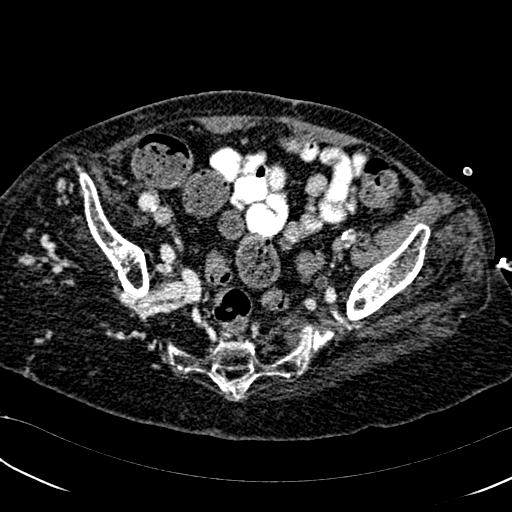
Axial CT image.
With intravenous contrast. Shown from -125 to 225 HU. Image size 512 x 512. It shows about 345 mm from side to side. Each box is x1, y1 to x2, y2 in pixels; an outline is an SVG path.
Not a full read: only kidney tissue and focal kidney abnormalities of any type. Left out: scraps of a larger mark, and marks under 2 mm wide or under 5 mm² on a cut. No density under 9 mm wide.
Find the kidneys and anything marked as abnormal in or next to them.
The slice lies below the level of the kidney, by about 12 cm; no kidney tissue is cut.